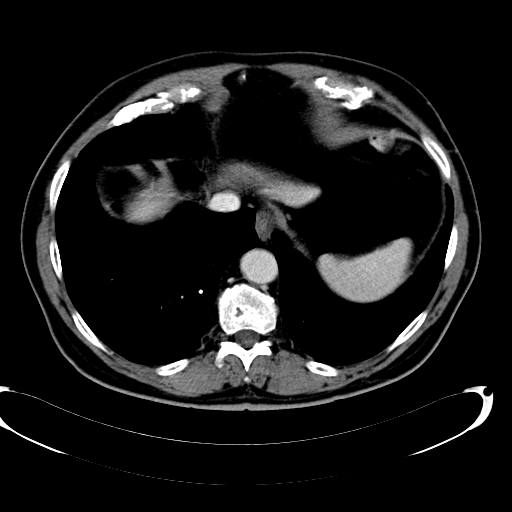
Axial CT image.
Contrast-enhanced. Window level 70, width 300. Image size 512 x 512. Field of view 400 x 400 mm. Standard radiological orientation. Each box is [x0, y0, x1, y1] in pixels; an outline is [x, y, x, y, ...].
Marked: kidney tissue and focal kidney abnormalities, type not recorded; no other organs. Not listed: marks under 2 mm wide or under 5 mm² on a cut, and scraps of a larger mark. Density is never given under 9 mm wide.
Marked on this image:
No kidney is on this slice, which lies roughly 7 cm above the level of the kidney.